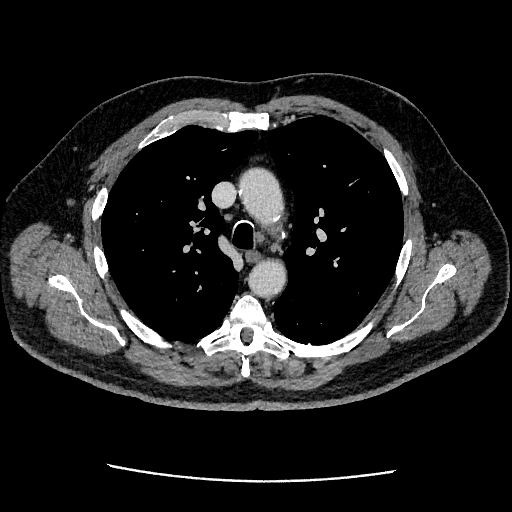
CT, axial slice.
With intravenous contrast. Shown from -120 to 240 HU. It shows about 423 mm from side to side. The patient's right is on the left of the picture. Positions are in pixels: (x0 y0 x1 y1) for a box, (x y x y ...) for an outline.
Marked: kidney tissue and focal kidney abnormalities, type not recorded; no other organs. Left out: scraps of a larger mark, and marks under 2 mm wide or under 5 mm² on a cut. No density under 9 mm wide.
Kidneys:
The slice lies above the level of the kidneys, by about 18 cm; no kidney tissue is cut.